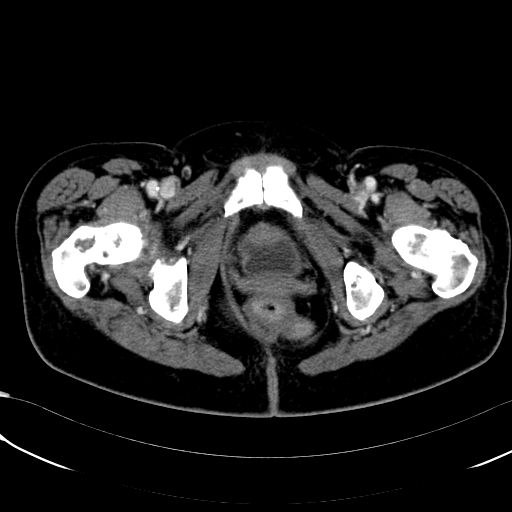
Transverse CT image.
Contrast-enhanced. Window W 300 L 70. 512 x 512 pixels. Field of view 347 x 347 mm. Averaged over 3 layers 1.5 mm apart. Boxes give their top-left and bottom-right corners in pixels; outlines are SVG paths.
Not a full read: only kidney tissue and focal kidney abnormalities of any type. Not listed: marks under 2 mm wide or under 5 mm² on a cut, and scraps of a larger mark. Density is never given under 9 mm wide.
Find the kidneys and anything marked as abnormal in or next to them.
The slice lies below the level of the kidneys, by roughly 17 cm; no kidney tissue is cut.